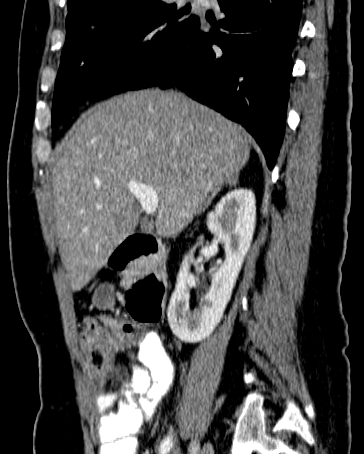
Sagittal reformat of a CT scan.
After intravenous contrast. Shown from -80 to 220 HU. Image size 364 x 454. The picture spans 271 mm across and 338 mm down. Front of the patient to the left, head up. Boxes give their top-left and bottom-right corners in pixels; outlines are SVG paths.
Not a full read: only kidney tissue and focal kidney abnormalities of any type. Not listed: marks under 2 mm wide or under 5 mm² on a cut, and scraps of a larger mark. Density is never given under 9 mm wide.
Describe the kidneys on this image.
Right kidney tissue: x1=165 y1=185 x2=258 y2=345.
The right kidney shows no marked focal lesion here.